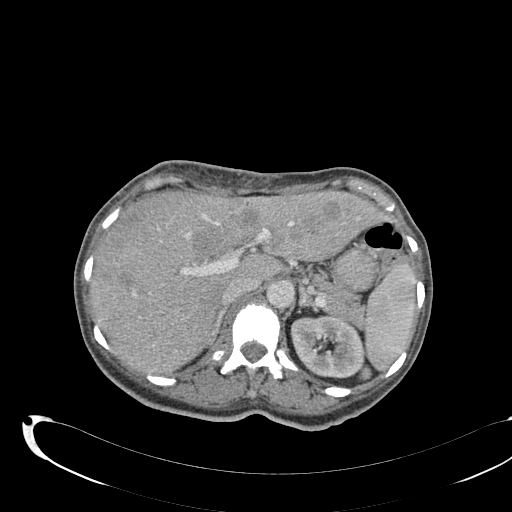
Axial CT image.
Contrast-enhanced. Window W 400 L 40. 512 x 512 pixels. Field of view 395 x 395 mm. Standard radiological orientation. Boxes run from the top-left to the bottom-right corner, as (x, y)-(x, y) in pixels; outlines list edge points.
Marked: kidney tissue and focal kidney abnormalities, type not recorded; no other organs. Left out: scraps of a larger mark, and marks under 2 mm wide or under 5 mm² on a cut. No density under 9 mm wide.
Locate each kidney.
The right kidney is not seen on this cut. Left kidney tissue: (290, 316)-(365, 378).
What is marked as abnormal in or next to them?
The left kidney shows no marked focal lesion here.